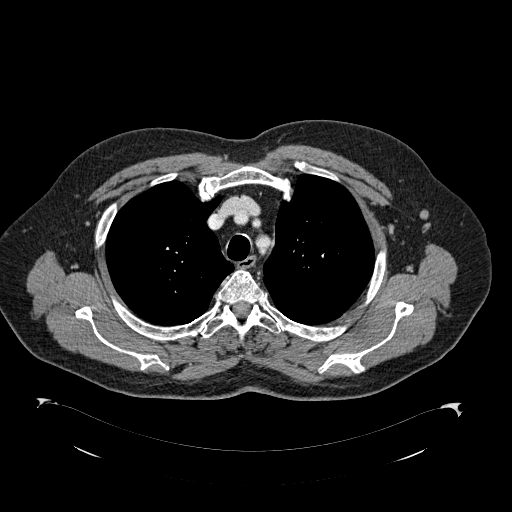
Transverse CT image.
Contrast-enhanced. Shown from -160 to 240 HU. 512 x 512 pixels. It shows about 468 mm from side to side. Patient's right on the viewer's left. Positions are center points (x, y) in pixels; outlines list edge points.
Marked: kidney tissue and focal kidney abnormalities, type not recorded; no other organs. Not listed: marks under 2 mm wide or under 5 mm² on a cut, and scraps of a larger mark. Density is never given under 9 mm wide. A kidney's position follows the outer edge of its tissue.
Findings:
No kidney is on this slice, which lies about 21 cm above the level of the kidneys.